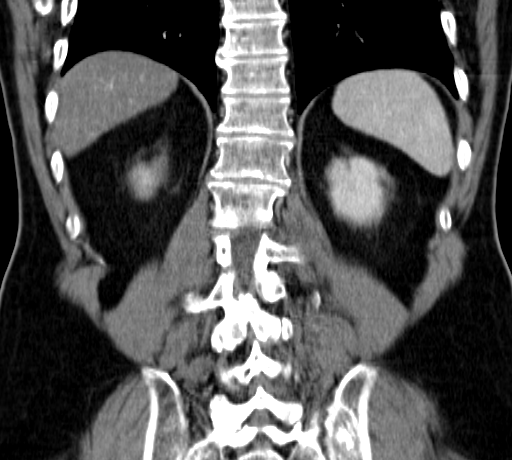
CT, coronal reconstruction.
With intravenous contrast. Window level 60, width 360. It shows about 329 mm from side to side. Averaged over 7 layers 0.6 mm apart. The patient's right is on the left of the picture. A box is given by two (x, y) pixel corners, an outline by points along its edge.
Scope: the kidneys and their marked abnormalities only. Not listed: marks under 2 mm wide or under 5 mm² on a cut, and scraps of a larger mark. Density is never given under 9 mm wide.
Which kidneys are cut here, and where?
Right kidney tissue: outline (139, 170) (150, 170) (156, 176) (158, 180) (156, 189) (151, 195) (147, 197) (140, 196) (135, 189) (134, 177) (136, 172). Left kidney tissue: outline (351, 156) (360, 156) (364, 158) (369, 161) (370, 164) (378, 172) (381, 173) (379, 185) (383, 198) (383, 214) (379, 217) (374, 218) (368, 223) (347, 222) (342, 214) (336, 211) (334, 203) (332, 180) (333, 163) (339, 160) (344, 161).
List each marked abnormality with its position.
No abnormality is recorded in either kidney on this cut.